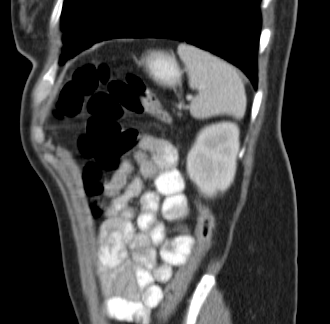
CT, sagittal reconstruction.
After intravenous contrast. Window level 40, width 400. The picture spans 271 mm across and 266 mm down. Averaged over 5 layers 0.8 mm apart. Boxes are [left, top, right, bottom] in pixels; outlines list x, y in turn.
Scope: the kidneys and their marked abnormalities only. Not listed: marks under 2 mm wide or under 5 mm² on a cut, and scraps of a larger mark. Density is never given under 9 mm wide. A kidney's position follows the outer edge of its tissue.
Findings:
The left renal parenchyma is at [184, 119, 242, 201].
No focal abnormality is marked in the left kidney on this image.